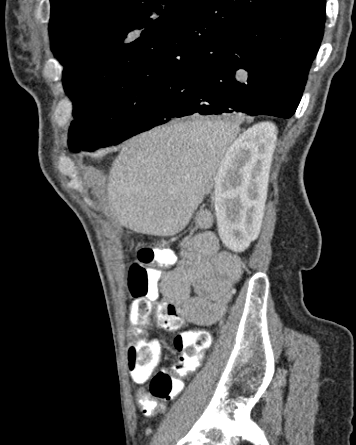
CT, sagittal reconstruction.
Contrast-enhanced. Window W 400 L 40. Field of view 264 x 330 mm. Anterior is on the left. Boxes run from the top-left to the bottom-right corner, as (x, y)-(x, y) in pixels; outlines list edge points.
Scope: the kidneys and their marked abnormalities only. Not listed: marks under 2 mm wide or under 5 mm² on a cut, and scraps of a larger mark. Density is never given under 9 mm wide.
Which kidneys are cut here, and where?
Left kidney tissue: outline (258, 123) (273, 124) (277, 136) (274, 160) (272, 162) (271, 168) (270, 184) (268, 187) (266, 211) (264, 215) (262, 230) (260, 232) (259, 237) (250, 246) (250, 248) (244, 252) (236, 253) (229, 249) (221, 241) (219, 234) (217, 232) (216, 215) (214, 211) (213, 201) (214, 187) (216, 183) (217, 174) (223, 163) (223, 160) (231, 147) (245, 132).
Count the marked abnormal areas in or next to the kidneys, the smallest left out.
None.
No abnormality is recorded in the left kidney on this cut.